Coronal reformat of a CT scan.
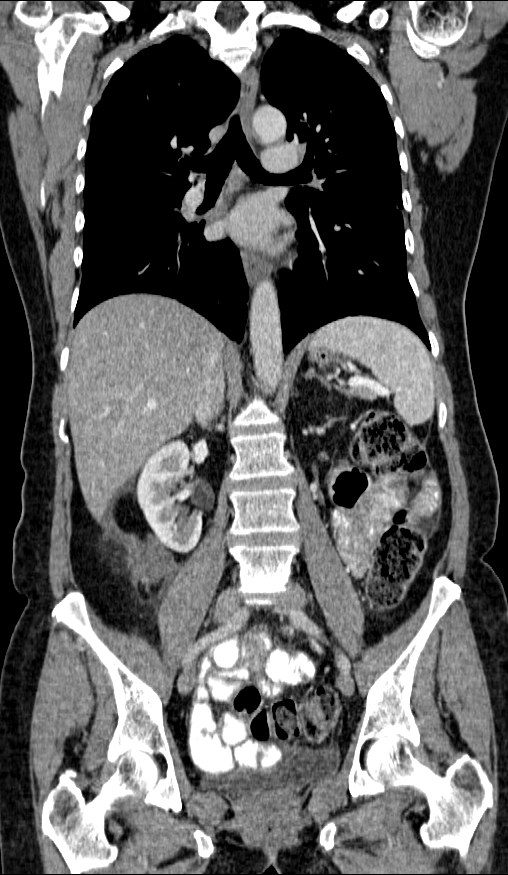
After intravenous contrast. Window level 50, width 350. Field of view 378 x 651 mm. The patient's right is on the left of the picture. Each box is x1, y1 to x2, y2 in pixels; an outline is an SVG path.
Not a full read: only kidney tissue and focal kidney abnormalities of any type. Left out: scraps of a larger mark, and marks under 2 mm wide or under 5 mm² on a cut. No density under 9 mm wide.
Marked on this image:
Right kidney tissue: outline M174 441L184 442L190 454V469L188 471L187 477L184 479V482L177 487L176 490L172 491L174 494H179L176 501V502L180 506V512L177 517L189 518L195 512L202 513V534L194 550L187 554H180L174 550H169L157 538L155 532L152 530V527L149 524L140 506V501L138 499V482L140 480L142 470L145 464L153 454L162 449L164 446Z. No left kidney on this image.
The right kidney shows no marked abnormality here.